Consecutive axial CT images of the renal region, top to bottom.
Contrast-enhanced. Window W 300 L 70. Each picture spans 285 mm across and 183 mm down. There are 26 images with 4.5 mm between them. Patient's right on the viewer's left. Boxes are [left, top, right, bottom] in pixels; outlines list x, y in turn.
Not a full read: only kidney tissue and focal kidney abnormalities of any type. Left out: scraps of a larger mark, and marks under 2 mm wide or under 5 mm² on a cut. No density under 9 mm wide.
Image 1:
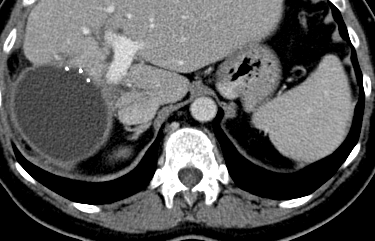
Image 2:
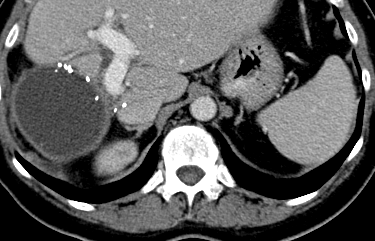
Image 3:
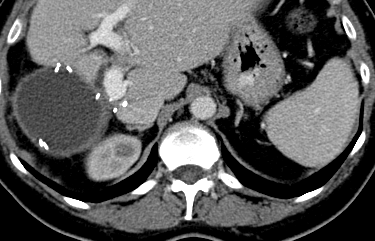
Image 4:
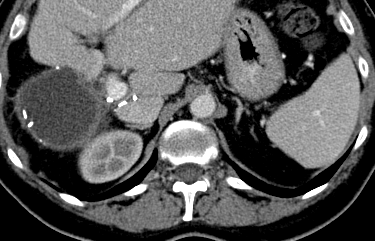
Right kidney: first seen on image 2. Image 2: right kidney [93, 139, 140, 176]. Images 1 to 4: no abnormality recorded.
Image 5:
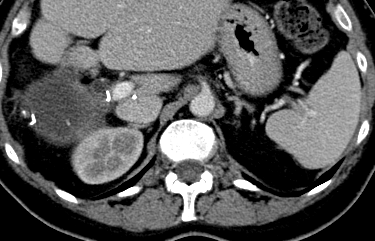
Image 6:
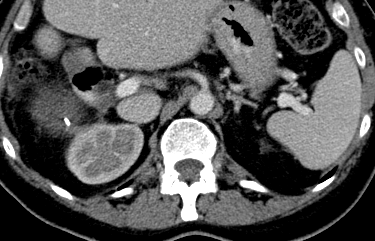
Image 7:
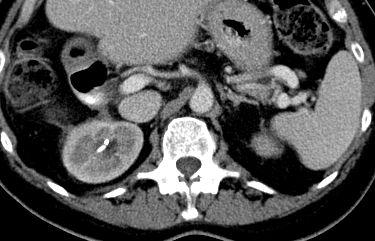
Left kidney: first seen on image 7. On image 6, right kidney [65, 122, 146, 187]. Images 5 to 7: no abnormality recorded.
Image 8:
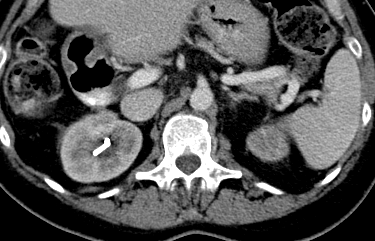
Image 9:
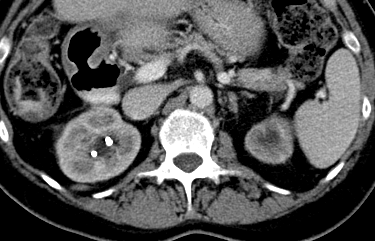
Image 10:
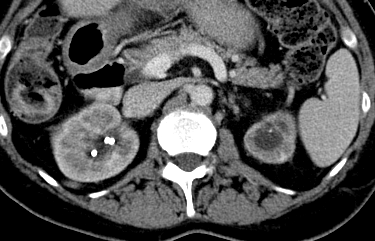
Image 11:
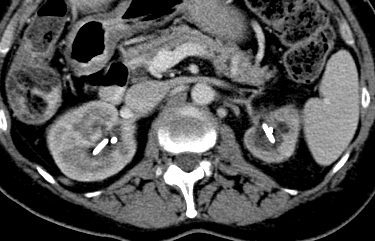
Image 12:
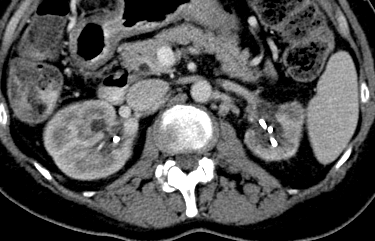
Image 11: right kidney [46, 99, 138, 184] and left kidney [242, 105, 302, 165]. Images 8 to 12: no abnormality recorded.
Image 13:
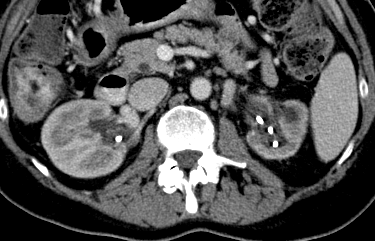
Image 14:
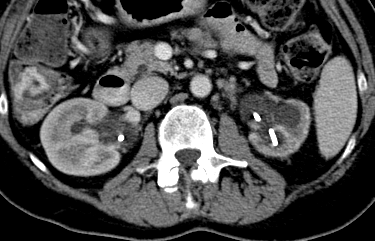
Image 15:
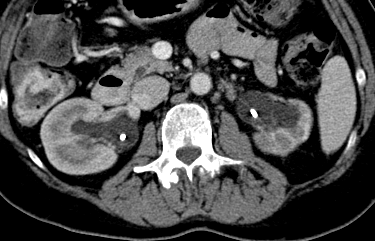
On image 13, right kidney [39, 97, 128, 182] and left kidney [245, 98, 309, 161]. Images 13 to 15: no abnormality recorded.
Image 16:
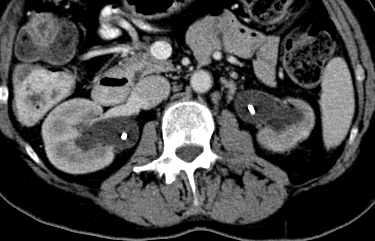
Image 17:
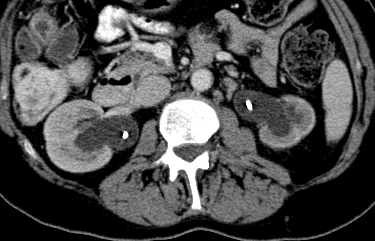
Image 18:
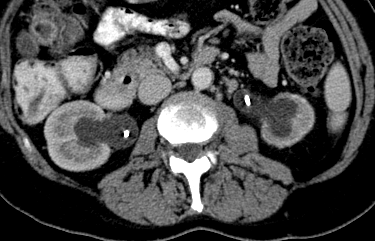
Image 16: right kidney [40, 96, 117, 176] and left kidney [254, 97, 317, 154]. Images 16 to 18: no abnormality recorded.
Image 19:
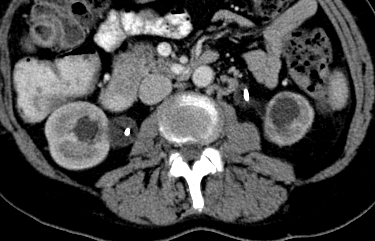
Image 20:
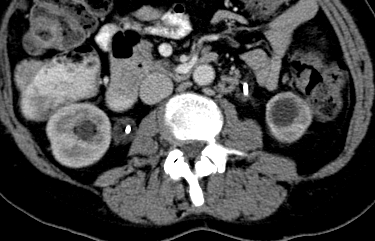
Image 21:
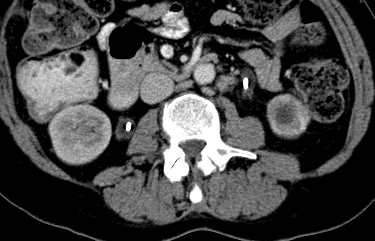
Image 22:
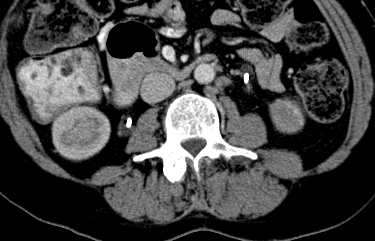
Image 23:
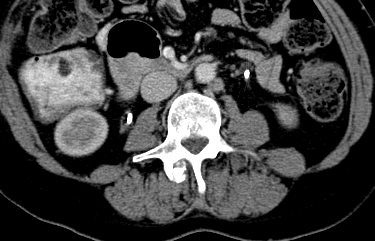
Image 19: right kidney [43, 101, 112, 171] and left kidney [262, 90, 316, 147]. No abnormality is marked on images 19 to 23. Left kidney: last seen on image 23.
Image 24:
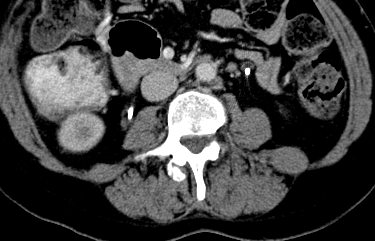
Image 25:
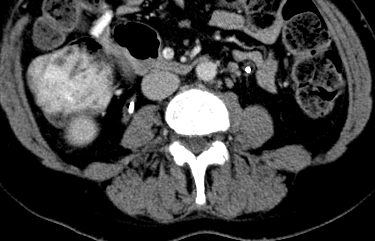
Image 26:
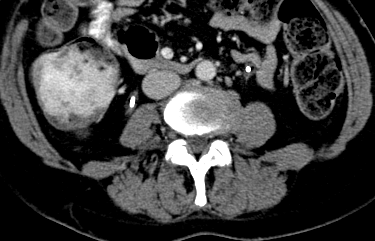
On image 24, right kidney [58, 110, 106, 153]. Images 24 to 26: no abnormality recorded. Right kidney: last seen on image 25.
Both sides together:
Right kidney: about 12 cm long, about 190 mL of kidney tissue, no marked abnormalities.
The left kidney measures about 8.5 cm from pole to pole (tissue volume about 60 mL), with no marked abnormalities.